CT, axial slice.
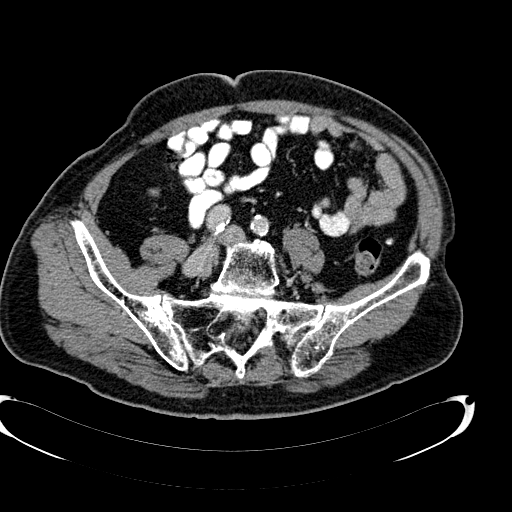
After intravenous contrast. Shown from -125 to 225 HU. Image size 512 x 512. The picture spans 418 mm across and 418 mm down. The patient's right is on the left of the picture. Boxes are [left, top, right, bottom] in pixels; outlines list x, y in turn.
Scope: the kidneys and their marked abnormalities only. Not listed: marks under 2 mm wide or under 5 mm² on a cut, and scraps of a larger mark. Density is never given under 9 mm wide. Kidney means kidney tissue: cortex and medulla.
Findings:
No kidney is on this slice, which lies roughly 6 cm below the level of the kidneys.